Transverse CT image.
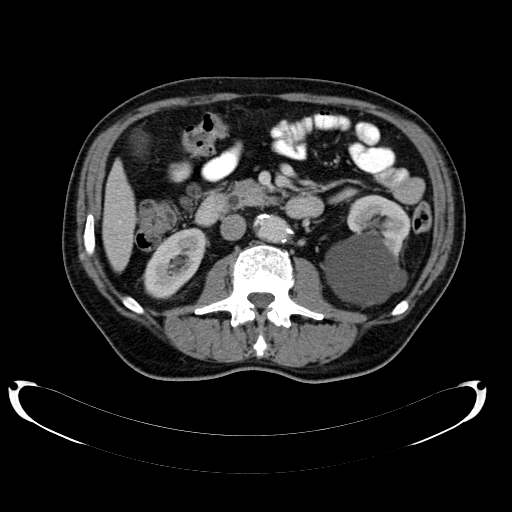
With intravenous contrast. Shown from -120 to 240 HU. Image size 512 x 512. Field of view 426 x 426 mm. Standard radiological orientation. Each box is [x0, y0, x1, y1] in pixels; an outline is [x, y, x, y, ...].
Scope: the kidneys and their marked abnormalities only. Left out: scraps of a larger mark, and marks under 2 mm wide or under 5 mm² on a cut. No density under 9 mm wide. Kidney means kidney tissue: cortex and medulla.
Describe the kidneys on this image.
Right kidney tissue: outline [193, 228, 201, 230, 206, 239, 206, 245, 203, 252, 203, 259, 199, 268, 190, 280, 187, 283, 185, 283, 172, 296, 166, 299, 152, 296, 147, 291, 147, 288, 144, 284, 147, 265, 159, 247, 169, 237, 173, 236, 183, 229], cut through its lower pole. Left kidney tissue: outline [370, 195, 385, 197, 400, 206, 405, 211, 410, 220, 410, 231, 402, 243, 399, 252, 399, 260, 395, 258, 383, 240, 387, 229, 385, 221, 381, 215, 376, 215, 372, 219, 370, 224, 364, 228, 362, 234, 354, 234, 354, 232, 349, 227, 348, 214, 353, 204, 359, 198].
Lesion of the left kidney, 72 by 64 mm, outline [368, 231, 374, 231, 375, 233, 381, 236, 398, 260, 398, 265, 407, 272, 409, 280, 406, 288, 403, 291, 394, 293, 382, 304, 362, 308, 359, 306, 343, 302, 337, 296, 326, 279, 324, 273, 324, 259, 329, 247, 334, 243, 346, 239, 352, 235, 367, 233]; average density 5 HU, near water density, lower than the kidney tissue beside it (about 105 HU).
The right kidney shows no marked lesion here.